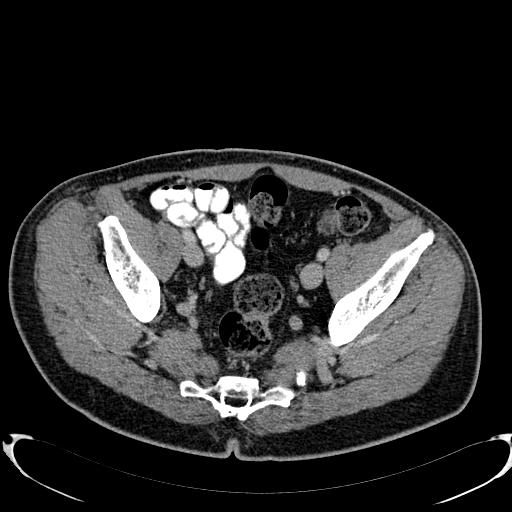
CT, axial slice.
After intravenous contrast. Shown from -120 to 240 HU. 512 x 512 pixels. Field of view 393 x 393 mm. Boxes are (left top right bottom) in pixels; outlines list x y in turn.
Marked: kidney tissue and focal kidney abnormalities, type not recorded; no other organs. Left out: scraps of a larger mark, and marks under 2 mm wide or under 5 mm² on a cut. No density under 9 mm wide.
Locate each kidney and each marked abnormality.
The slice lies below the level of the kidneys, by about 11 cm; no kidney tissue is cut.